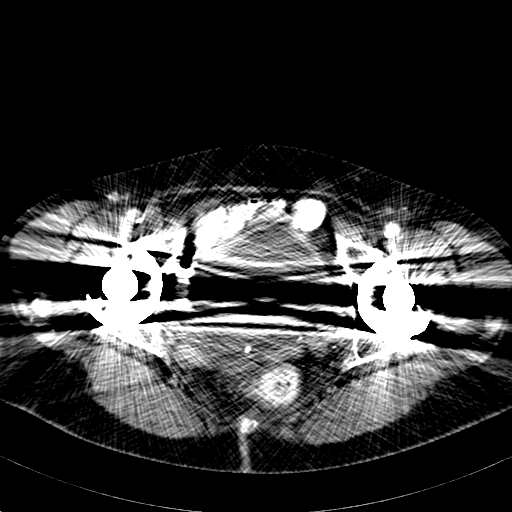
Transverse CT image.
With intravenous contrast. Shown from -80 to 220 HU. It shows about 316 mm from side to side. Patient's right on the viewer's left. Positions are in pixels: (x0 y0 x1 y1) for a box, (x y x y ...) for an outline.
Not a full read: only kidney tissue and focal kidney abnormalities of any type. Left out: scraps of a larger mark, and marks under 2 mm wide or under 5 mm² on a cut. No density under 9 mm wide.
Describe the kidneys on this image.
This slice is about 17 cm below the level of the kidneys and shows no kidney.